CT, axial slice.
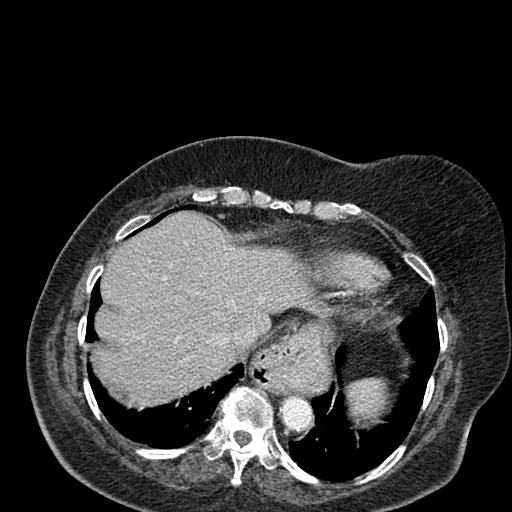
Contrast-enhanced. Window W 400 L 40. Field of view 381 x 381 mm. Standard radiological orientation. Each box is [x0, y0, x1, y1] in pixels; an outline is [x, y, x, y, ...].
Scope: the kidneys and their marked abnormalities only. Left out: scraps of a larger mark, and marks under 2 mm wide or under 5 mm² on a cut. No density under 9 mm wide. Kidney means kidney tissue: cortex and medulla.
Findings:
No kidney is on this slice, which lies roughly 3 cm above the level of the kidneys.